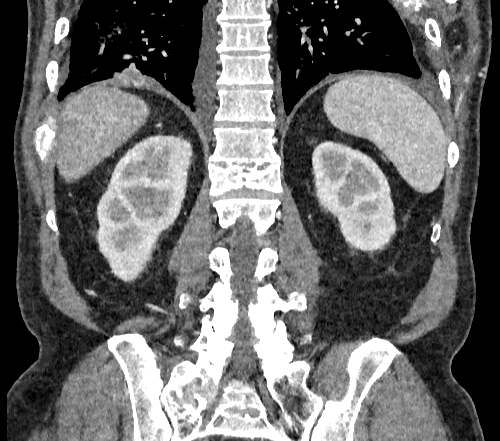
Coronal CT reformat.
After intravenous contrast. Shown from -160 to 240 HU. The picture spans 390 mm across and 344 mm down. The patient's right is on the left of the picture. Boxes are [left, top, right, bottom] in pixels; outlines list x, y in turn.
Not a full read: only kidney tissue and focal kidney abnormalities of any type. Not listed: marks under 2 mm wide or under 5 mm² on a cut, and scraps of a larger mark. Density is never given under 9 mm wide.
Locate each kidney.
Right kidney [95, 131, 194, 284]. Left kidney tissue: [310, 138, 399, 254].
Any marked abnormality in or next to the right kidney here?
No. The right kidney shows no marked lesion here.
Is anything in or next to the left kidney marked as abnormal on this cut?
No. No focal abnormality is marked in the left kidney on this image.